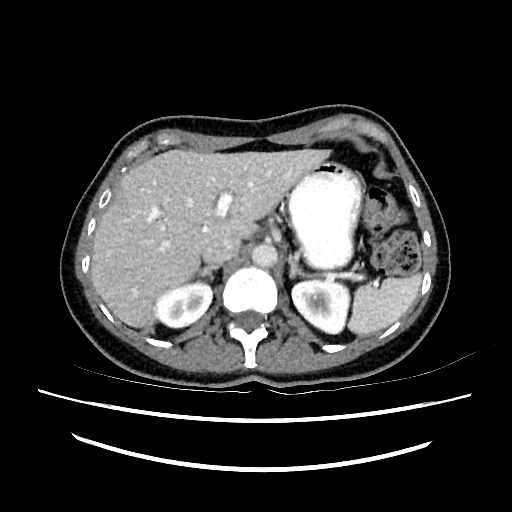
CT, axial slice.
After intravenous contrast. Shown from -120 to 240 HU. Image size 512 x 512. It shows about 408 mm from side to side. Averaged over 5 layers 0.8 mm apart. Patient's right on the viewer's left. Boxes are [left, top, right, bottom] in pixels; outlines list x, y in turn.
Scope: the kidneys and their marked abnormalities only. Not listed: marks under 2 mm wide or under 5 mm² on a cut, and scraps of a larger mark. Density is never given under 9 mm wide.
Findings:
Right kidney tissue: [153, 281, 215, 330], at the level of its upper pole. Left kidney tissue: [289, 279, 352, 336], cut through its upper pole.
No focal lesion is recorded in either kidney on this cut.